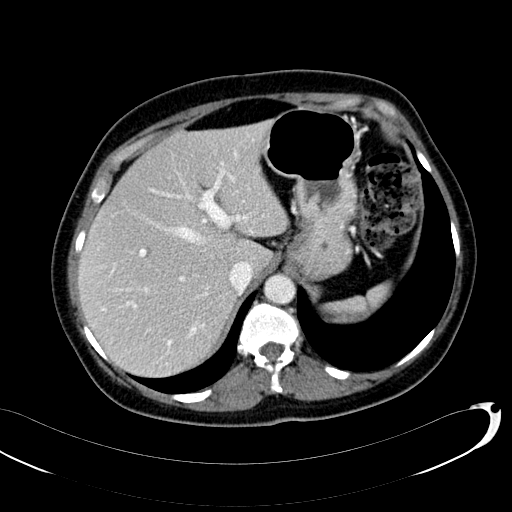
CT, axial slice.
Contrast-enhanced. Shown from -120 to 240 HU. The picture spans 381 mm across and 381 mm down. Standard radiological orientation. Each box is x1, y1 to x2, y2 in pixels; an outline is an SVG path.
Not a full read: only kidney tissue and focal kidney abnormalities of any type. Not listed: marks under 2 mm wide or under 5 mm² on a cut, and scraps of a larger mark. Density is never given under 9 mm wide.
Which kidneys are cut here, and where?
This slice is about 3 cm above the level of the kidneys and shows no kidney.
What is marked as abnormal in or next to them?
None.